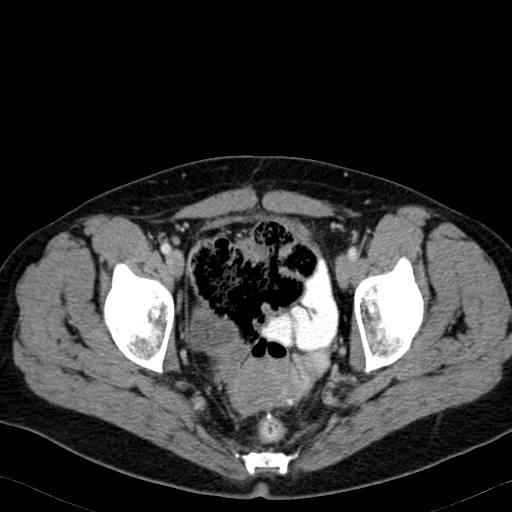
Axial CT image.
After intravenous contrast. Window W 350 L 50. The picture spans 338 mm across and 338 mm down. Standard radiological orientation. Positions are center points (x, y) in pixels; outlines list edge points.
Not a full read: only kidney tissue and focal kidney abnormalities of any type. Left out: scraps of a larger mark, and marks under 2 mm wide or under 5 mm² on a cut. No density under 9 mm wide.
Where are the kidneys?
This slice is roughly 14 cm below the level of the kidneys and shows no kidney.
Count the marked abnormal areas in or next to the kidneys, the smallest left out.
None.